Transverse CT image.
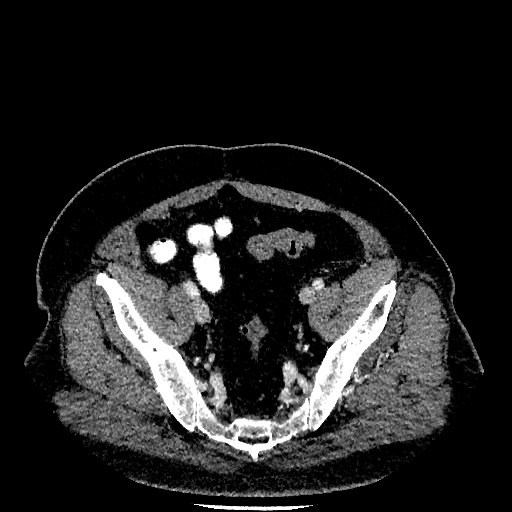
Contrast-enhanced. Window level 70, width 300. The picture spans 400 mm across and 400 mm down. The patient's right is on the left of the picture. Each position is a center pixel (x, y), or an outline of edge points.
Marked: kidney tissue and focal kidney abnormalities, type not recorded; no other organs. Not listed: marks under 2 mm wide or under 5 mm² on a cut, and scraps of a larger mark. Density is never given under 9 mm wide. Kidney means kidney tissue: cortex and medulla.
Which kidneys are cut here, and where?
No kidney is on this slice, which lies about 10 cm below the level of the kidney.
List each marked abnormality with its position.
None.